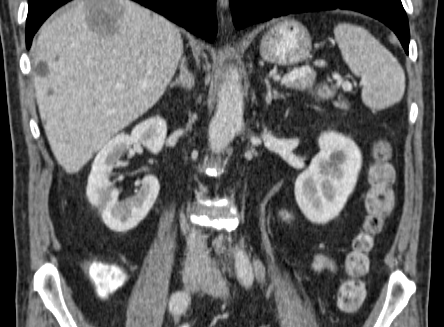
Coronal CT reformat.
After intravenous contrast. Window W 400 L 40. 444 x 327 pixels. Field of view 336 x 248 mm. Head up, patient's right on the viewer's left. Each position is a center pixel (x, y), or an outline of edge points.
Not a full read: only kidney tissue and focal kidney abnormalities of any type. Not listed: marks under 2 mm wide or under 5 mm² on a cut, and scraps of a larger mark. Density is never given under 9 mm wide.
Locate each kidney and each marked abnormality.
Right kidney tissue: outline (148, 119) (163, 119) (167, 127) (167, 136) (165, 138) (163, 146) (159, 152) (149, 152) (142, 146) (141, 143) (137, 143) (133, 145) (132, 148) (120, 158) (118, 166) (112, 170) (111, 186) (118, 193) (118, 199) (121, 202) (122, 200) (126, 200) (135, 194) (136, 190) (139, 187) (138, 185) (142, 183) (141, 180) (145, 176) (155, 176) (159, 181) (159, 195) (148, 214) (140, 221) (137, 226) (129, 232) (113, 232) (105, 223) (101, 216) (101, 213) (96, 208) (93, 207) (93, 205) (90, 203) (87, 197) (87, 183) (89, 181) (90, 172) (93, 167) (95, 157) (108, 141) (118, 136) (120, 133) (130, 134) (132, 129). Left kidney tissue: outline (322, 133) (339, 133) (345, 137) (349, 137) (354, 141) (354, 143) (358, 146) (361, 153) (361, 168) (358, 173) (354, 188) (351, 191) (350, 195) (347, 198) (346, 204) (339, 214) (325, 224) (314, 224) (301, 212) (298, 207) (296, 200) (296, 180) (297, 176) (309, 167) (312, 160) (315, 157) (320, 147) (318, 141).
| Finding | Site and notes | Size | Density | Location |
|---|---|---|---|---|
| focal abnormality, right kidney | only its edge is cut here | - | - | center (103, 200) |
| focal abnormality, left kidney | - | 1.0 x 1.0 cm | mean about 20 HU, close to water in density, darker than the nearby kidney tissue (about 140 HU) | center (337, 157) |